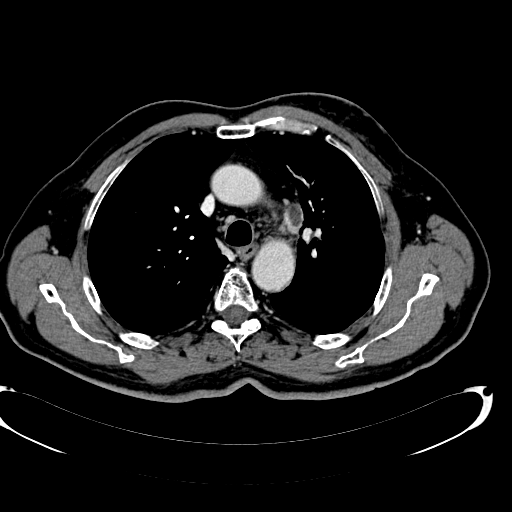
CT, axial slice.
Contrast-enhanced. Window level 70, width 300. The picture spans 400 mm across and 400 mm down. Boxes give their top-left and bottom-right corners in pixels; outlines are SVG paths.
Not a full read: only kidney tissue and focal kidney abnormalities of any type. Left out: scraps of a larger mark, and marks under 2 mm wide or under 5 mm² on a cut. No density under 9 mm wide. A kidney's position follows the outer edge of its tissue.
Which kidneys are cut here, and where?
No kidney is on this slice, which lies roughly 21 cm above the level of the kidney.
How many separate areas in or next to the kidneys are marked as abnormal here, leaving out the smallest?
None.